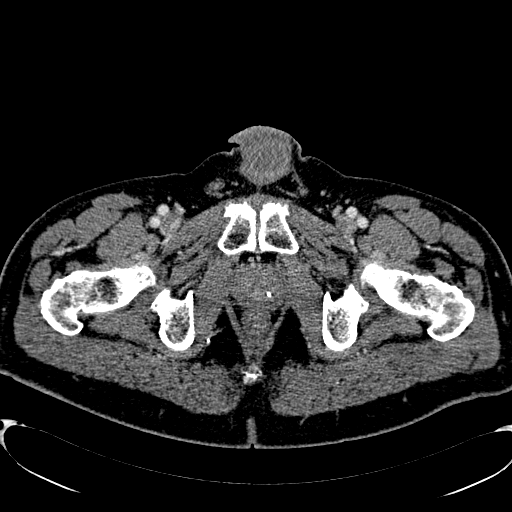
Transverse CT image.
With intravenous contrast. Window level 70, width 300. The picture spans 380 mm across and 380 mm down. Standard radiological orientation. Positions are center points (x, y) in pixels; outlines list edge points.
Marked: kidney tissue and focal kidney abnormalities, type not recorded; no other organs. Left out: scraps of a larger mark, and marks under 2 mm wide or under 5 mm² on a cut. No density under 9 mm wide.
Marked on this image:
The slice lies below the level of the kidney, by about 21 cm; no kidney tissue is cut.